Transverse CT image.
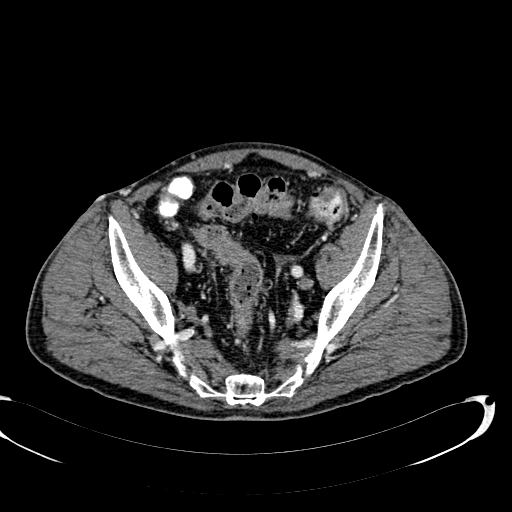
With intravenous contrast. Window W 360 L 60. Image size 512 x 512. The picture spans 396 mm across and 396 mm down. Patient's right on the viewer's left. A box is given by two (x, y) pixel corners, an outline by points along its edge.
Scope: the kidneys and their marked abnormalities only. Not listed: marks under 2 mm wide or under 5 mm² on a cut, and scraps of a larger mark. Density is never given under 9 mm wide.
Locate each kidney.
No kidney is on this slice, which lies about 11 cm below the level of the kidney.
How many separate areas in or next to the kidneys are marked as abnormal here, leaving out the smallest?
None.